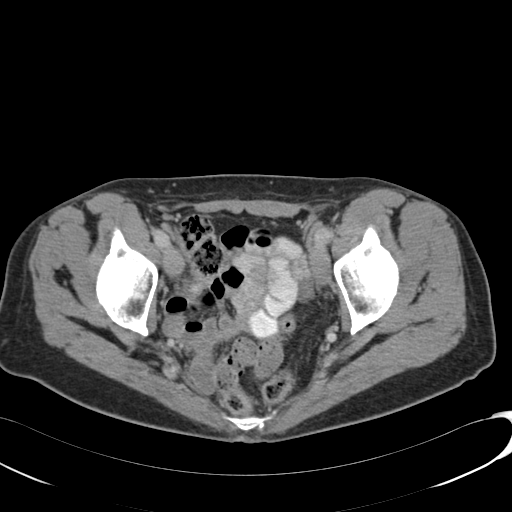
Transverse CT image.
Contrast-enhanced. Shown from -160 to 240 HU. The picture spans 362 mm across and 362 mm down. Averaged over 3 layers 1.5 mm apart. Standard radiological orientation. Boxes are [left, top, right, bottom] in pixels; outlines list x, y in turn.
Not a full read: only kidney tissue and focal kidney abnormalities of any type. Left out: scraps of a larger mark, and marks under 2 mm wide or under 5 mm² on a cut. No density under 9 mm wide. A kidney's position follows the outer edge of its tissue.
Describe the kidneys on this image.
This slice is about 16 cm below the level of the kidneys and shows no kidney.